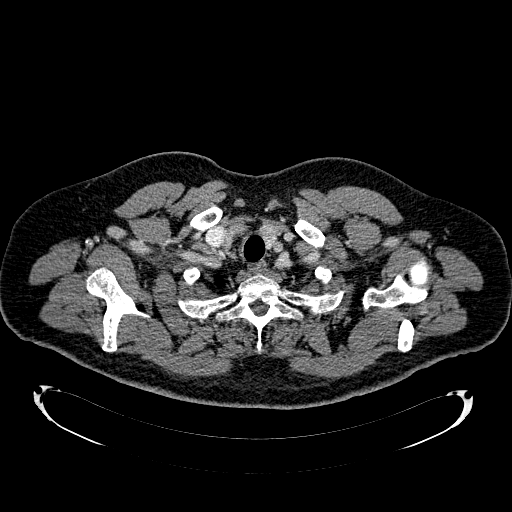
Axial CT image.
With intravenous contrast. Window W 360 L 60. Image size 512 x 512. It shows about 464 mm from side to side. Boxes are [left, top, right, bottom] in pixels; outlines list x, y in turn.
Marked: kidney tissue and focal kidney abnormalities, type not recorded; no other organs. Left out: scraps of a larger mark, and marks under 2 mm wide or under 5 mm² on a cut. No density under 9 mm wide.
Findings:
No kidney is on this slice, which lies about 27 cm above the level of the kidneys.